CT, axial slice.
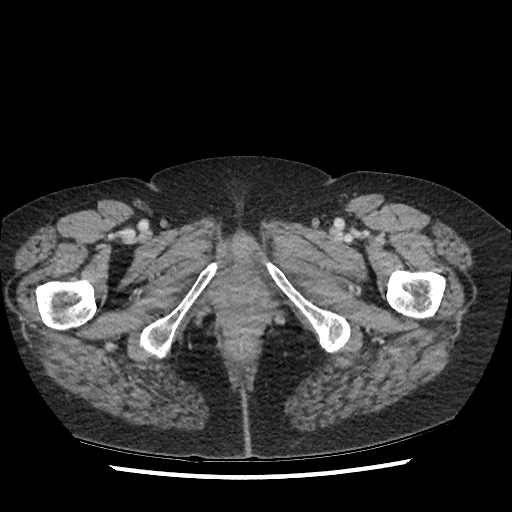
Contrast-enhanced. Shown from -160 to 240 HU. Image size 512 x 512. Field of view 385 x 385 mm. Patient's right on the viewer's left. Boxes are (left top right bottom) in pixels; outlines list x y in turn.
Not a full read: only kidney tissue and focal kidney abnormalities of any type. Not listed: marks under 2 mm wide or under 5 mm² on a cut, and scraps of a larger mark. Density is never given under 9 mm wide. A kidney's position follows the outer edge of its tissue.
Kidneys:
No kidney is on this slice, which lies roughly 24 cm below the level of the kidneys.